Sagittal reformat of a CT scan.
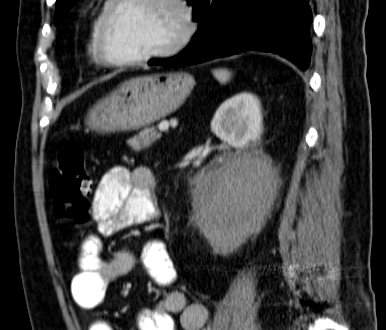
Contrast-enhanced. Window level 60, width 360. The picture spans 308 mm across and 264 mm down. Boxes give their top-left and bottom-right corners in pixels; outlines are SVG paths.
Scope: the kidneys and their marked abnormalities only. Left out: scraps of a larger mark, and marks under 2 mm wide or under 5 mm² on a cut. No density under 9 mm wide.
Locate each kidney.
Left kidney tissue: outline M241 92L252 93L256 96L260 101V105L262 108V134L256 142L253 141L251 143L254 150L234 149L228 146L221 139L212 133V119L215 112L225 100Z.
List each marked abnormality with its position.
- Lesion of the left kidney, 87 x 66 mm, outline M228 150H257L266 155L278 175L277 185L275 187L278 192L276 195L277 197L273 199L275 200V204L271 210V213L260 229L257 232L250 235L244 241H242L234 251L222 254L215 251L204 236L190 222L189 216L194 207L193 194L196 187L197 176L201 173V171H204L215 158Z; mean about 55 HU, lower than the kidney tissue beside it (about 95 HU).
- Left renal lesion, at x1=248 y1=140 x2=254 y2=145; seen only at its margin on this cut.